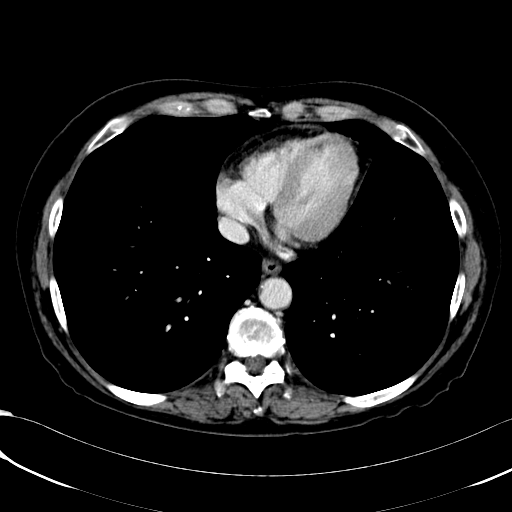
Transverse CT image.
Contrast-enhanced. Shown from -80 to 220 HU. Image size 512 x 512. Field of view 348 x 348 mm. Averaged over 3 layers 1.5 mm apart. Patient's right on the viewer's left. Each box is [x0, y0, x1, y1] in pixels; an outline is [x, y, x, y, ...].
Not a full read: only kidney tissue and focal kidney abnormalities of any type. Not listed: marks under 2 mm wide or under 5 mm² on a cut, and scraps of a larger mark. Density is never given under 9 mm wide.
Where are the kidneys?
No kidney is on this slice, which lies about 8 cm above the level of the kidneys.
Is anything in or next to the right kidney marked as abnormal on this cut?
No.
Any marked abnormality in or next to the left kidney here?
No.